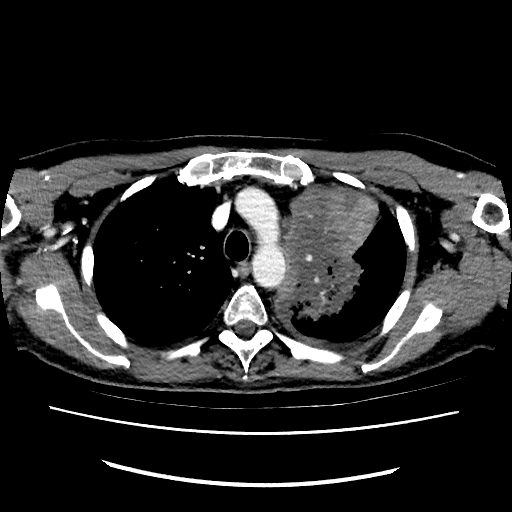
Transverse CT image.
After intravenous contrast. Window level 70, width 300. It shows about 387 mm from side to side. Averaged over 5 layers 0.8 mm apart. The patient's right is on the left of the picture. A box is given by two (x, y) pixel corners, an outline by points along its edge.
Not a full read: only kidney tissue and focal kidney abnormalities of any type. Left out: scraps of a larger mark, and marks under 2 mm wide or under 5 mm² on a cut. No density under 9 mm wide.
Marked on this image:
This slice is about 21 cm above the level of the kidney and shows no kidney.